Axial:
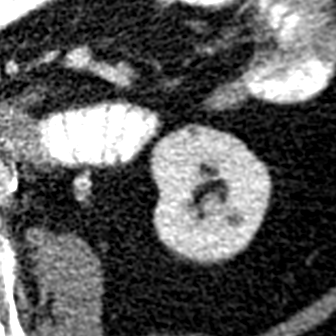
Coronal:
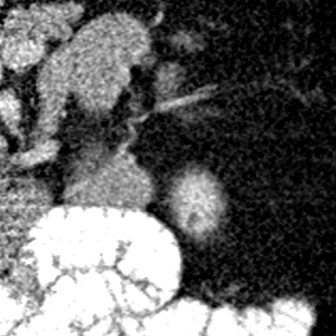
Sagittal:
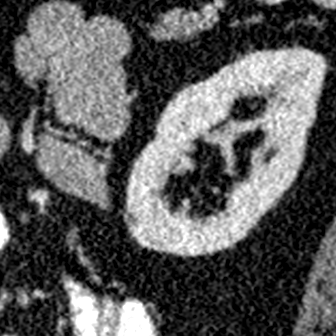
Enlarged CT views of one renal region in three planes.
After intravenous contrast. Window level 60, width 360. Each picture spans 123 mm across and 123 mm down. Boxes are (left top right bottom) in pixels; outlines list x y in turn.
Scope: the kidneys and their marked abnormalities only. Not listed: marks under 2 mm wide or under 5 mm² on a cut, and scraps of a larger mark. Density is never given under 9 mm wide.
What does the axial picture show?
Left kidney (149 125 274 265), at the level of its lower pole.
Abnormality of the left kidney, at (186 125 202 137); under 5 mm on this cut. Left renal abnormality, at (228 212 244 227); smaller than 5 mm in this plane.
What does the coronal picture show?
Left kidney tissue: (170 170 223 236).
Abnormality of the left kidney, lower pole, 6 by 4 mm, at (186 210 203 228).
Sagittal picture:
Left kidney (125 44 327 260).
5 by 3 mm abnormality of the left kidney, anterior lower pole, at (124 210 138 227).
The abnormality at (186 125 202 137) (axial), (186 210 203 228) (coronal) and (124 210 138 227) (sagittal) is one and the same: left kidney, anterior lower pole.